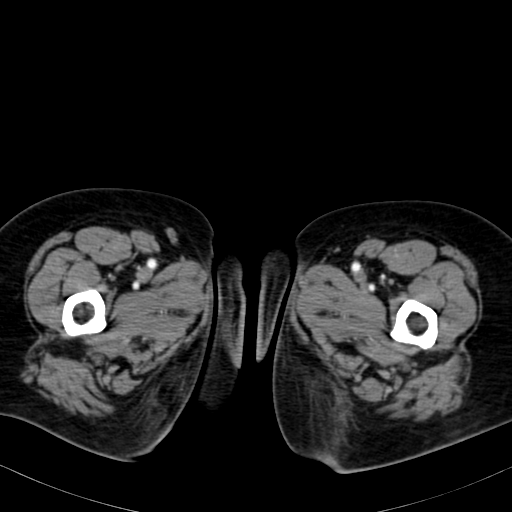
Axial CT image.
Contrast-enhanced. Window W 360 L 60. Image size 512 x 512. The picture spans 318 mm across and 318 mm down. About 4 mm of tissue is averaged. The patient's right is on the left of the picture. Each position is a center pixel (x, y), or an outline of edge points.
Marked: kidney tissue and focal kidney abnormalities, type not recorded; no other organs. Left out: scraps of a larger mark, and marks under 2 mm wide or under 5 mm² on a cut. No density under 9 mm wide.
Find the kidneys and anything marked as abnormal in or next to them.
No kidney is on this slice, which lies roughly 26 cm below the level of the kidneys.